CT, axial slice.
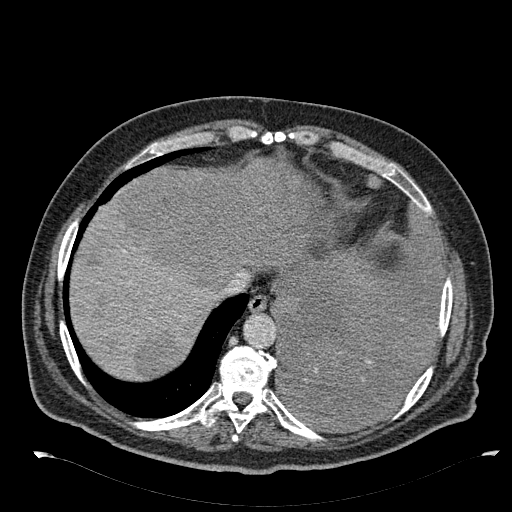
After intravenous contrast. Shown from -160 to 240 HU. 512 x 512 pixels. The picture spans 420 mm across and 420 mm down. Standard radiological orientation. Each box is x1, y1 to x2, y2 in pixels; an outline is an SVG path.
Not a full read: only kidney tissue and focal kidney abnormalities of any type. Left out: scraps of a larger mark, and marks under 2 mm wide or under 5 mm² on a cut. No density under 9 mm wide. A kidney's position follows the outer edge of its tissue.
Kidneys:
The slice lies above the level of the kidneys, by about 8 cm; no kidney tissue is cut.